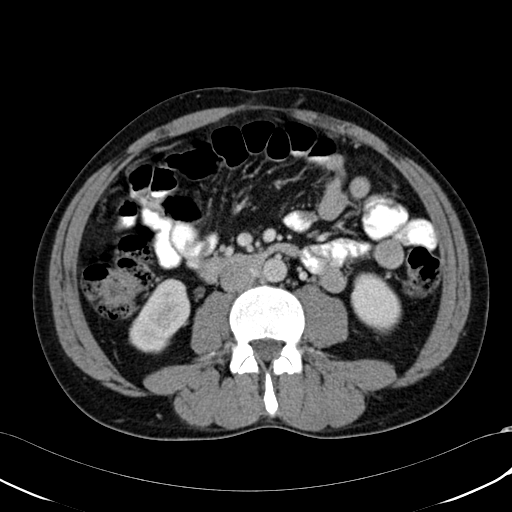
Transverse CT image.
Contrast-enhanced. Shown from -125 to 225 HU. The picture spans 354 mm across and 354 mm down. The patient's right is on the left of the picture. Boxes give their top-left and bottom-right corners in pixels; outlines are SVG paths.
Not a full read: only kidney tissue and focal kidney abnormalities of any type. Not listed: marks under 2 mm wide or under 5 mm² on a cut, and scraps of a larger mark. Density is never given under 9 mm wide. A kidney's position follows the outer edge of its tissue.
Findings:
Right kidney x1=129 y1=278 x2=192 y2=354, at the level of its lower third. The left renal parenchyma is at x1=350 y1=273 x2=401 y2=331, cut through its lower third.
No focal abnormality is recorded in either kidney on this cut.